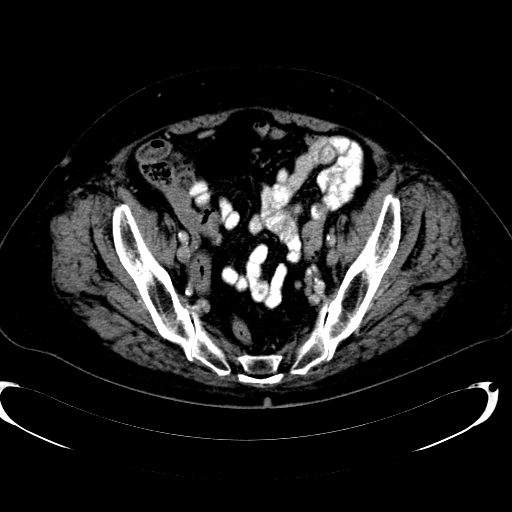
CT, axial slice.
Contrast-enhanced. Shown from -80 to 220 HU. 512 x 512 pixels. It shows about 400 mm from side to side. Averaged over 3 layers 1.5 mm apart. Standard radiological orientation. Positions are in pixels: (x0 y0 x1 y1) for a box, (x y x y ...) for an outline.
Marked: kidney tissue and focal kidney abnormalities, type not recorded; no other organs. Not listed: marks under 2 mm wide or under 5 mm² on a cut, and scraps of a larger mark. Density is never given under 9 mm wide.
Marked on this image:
No kidney is on this slice, which lies roughly 8 cm below the level of the kidneys.